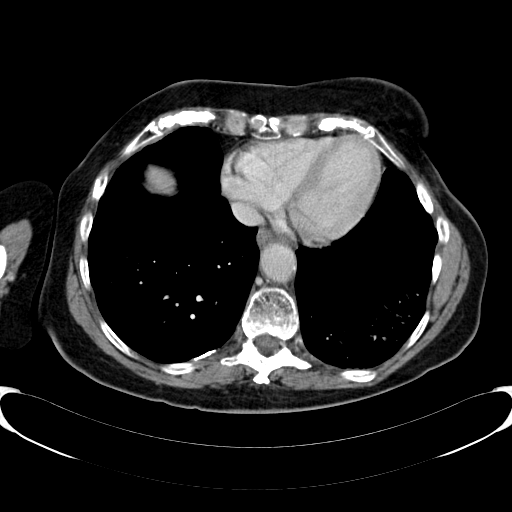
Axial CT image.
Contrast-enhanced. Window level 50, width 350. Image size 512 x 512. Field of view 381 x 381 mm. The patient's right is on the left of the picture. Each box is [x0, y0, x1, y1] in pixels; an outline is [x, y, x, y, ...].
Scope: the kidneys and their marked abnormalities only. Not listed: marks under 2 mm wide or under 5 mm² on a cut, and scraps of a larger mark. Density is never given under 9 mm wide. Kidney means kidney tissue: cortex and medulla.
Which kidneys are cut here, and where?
No kidney is on this slice, which lies about 3 cm above the level of the kidneys.
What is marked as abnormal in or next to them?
None.